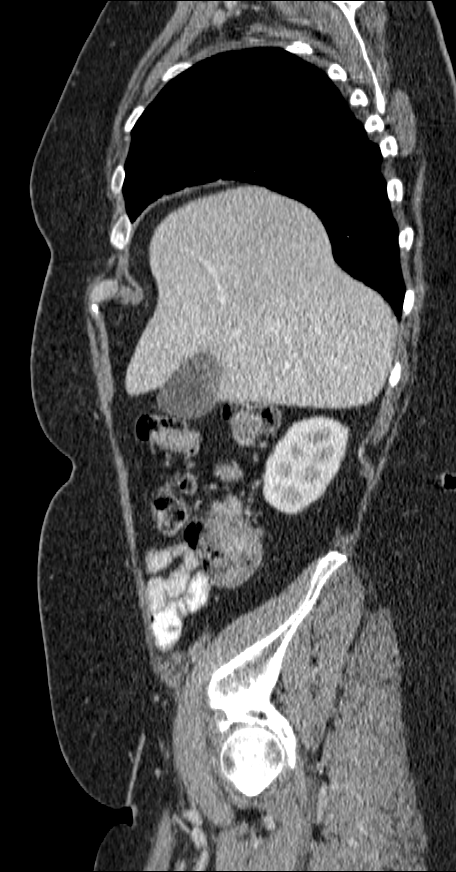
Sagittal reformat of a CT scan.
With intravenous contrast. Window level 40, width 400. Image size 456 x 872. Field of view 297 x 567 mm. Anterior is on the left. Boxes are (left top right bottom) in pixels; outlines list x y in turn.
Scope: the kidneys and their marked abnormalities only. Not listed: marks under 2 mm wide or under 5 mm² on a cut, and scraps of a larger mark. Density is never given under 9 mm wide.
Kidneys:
Right kidney tissue: (262 415 349 516).
No focal abnormality is marked in the right kidney on this image.